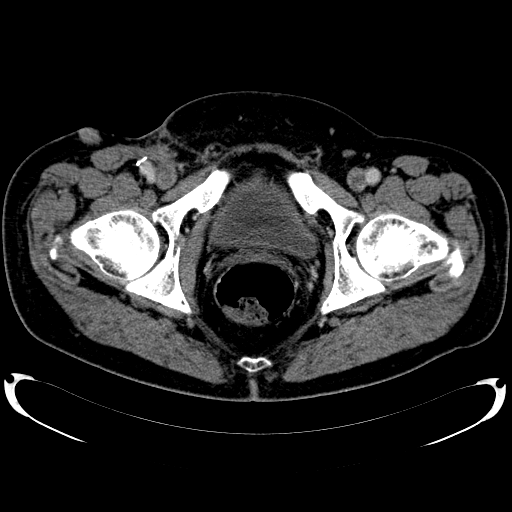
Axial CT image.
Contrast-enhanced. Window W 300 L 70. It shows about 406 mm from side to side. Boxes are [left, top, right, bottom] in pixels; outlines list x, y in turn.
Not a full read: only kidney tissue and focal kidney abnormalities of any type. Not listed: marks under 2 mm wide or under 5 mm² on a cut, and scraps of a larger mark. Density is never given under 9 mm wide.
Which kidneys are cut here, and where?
The slice lies below the level of the kidneys, by roughly 19 cm; no kidney tissue is cut.
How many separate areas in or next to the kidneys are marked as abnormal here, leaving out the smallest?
None.